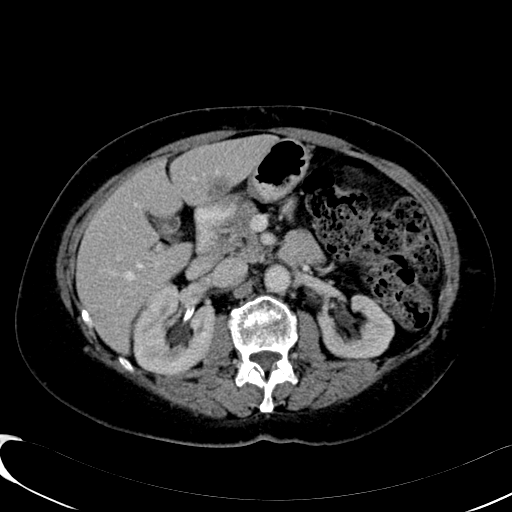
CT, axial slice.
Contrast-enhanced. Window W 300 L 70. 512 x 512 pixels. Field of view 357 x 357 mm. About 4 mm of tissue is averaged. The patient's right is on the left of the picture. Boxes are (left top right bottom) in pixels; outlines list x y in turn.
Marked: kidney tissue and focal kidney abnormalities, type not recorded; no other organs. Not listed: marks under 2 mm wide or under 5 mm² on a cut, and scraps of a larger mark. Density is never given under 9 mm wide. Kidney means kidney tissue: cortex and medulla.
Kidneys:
Right kidney tissue: outline (166 285 176 285 178 290 178 312 176 308 174 314 169 318 169 322 165 329 166 340 168 341 170 349 178 349 179 347 188 345 191 336 194 335 194 329 191 326 191 320 201 308 212 308 215 316 214 331 212 332 211 344 209 345 207 354 191 369 179 371 178 373 155 373 154 371 148 371 136 361 135 357 136 321 141 315 143 308 148 304 153 295 162 290). Left kidney tissue: outline (354 295 366 295 367 297 376 301 376 303 379 304 383 312 387 314 392 320 394 325 394 336 392 341 390 342 389 347 380 356 372 357 371 359 342 358 340 356 337 356 336 354 331 353 324 344 323 337 321 336 321 329 317 321 318 315 321 313 326 313 329 315 334 323 334 327 336 328 337 332 342 336 344 340 349 341 360 336 361 327 366 322 366 318 362 314 353 311 353 309 351 308 351 298); the slice crosses its middle third.
No focal abnormality is marked in either kidney on this image.